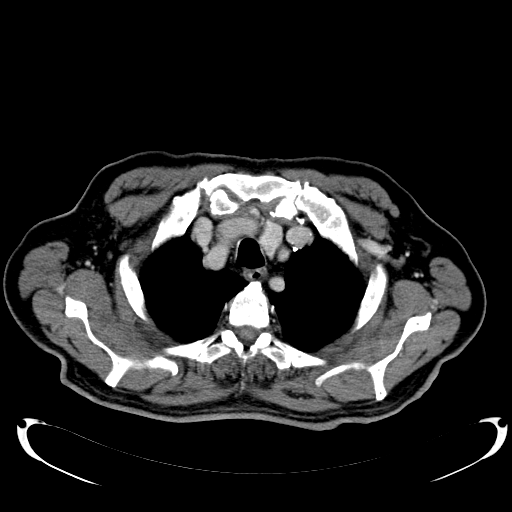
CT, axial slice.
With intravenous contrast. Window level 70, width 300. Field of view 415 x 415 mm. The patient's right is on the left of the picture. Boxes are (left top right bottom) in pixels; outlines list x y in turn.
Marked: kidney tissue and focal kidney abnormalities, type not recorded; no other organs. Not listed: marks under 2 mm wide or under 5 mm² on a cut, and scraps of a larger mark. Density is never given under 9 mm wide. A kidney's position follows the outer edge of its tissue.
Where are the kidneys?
No kidney is on this slice, which lies roughly 27 cm above the level of the kidneys.
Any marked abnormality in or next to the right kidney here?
No.
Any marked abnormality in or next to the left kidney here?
No.